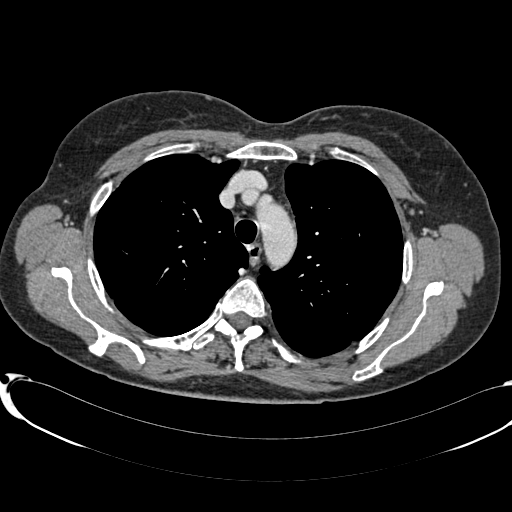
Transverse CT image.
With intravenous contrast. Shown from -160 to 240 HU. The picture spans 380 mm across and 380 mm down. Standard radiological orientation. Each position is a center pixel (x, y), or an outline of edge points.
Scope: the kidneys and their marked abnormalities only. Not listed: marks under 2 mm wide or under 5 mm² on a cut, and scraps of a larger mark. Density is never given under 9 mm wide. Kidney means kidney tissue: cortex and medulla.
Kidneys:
This slice is roughly 23 cm above the level of the kidneys and shows no kidney.